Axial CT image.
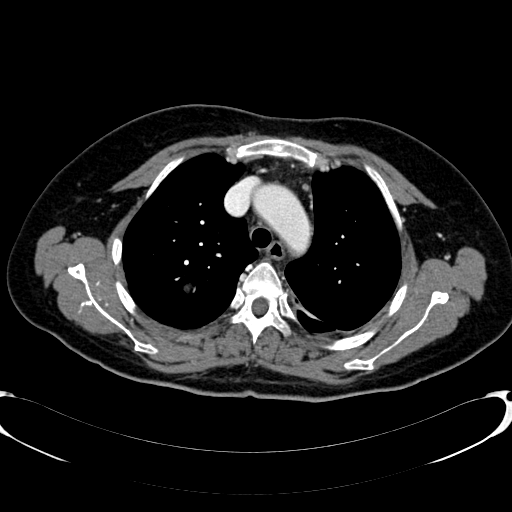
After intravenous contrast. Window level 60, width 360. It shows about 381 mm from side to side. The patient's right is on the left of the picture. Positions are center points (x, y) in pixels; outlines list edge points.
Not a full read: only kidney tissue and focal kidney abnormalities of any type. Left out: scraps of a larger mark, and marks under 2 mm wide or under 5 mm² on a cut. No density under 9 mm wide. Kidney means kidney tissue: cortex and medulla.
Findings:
This slice is about 15 cm above the level of the kidneys and shows no kidney.